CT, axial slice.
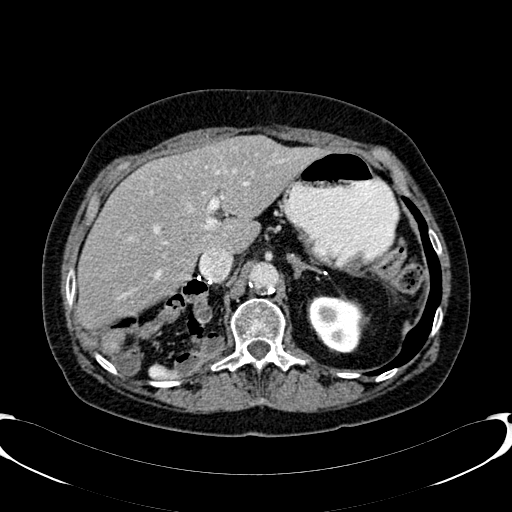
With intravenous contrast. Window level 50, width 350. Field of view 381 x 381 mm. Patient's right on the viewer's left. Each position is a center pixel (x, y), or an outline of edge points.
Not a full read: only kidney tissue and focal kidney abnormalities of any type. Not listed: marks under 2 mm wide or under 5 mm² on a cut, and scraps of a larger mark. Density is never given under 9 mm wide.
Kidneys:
No right kidney on this image. Left kidney tissue: outline (318, 297) (339, 298) (340, 300) (351, 302) (360, 309) (360, 340) (355, 351) (336, 351) (335, 349) (329, 348) (318, 336) (316, 330) (313, 327) (312, 322) (310, 321) (310, 302) (314, 298), cut through its upper pole.
The left kidney shows no marked focal abnormality here.